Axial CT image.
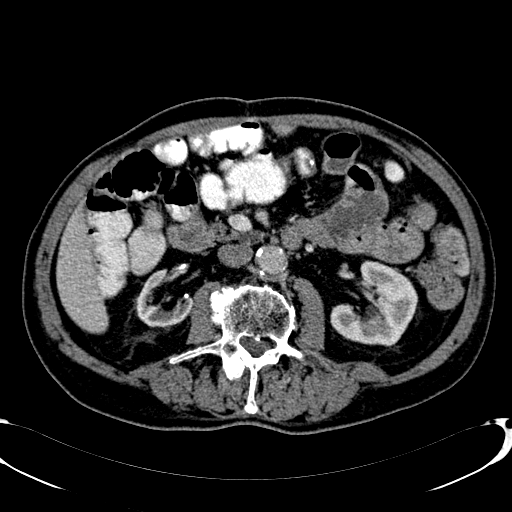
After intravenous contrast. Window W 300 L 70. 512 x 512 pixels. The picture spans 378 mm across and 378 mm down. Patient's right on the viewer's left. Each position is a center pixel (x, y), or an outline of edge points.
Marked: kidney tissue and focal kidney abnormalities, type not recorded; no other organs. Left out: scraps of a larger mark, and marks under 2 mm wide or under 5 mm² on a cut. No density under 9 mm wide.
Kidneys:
Right kidney tissue: outline (162, 268) (166, 268) (168, 273) (162, 284) (153, 293) (153, 301) (161, 305) (164, 309) (168, 311) (178, 308) (186, 299) (192, 298) (192, 307) (190, 312) (182, 320) (175, 324) (169, 326) (149, 326) (139, 318) (137, 314) (137, 301) (144, 287) (145, 282) (155, 272), cut through its interpolar region. Left kidney tissue: outline (364, 261) (377, 261) (378, 263) (385, 264) (388, 267) (394, 268) (402, 275) (404, 275) (413, 284) (414, 289) (416, 290) (418, 297) (416, 312) (414, 313) (414, 316) (412, 321) (409, 323) (408, 328) (405, 330) (405, 332) (402, 334) (401, 339) (396, 344) (366, 344) (360, 343) (359, 341) (349, 340) (337, 332) (333, 328) (332, 322) (330, 321) (330, 313) (332, 312) (333, 307) (337, 305) (352, 306) (354, 311) (359, 313) (363, 317) (369, 317) (372, 314) (377, 313) (379, 311) (378, 292) (374, 287) (371, 287) (369, 284) (364, 282) (362, 272) (360, 271) (360, 267) (362, 266); the slice crosses its interpolar region.
The left kidney shows no marked focal lesion here.